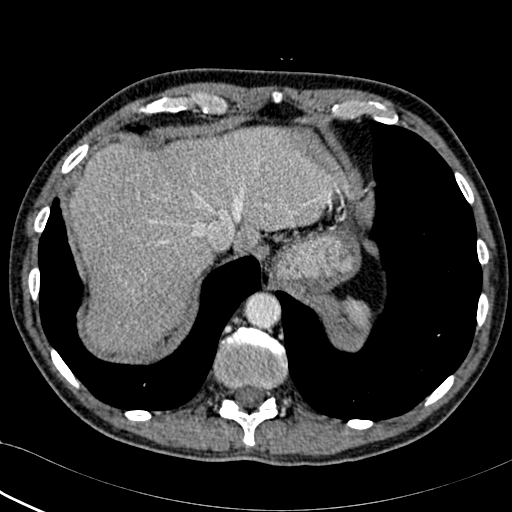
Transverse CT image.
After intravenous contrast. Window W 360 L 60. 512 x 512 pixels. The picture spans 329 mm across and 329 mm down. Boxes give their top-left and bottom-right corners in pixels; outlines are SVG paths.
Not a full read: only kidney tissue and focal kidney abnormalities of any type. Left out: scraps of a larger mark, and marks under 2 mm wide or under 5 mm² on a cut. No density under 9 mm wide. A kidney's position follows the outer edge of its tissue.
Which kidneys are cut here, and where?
The slice lies above the level of the kidney, by about 3 cm; no kidney tissue is cut.
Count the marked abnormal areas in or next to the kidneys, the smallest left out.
None.